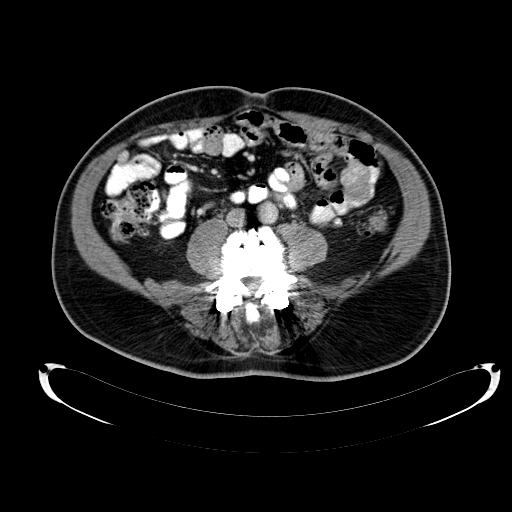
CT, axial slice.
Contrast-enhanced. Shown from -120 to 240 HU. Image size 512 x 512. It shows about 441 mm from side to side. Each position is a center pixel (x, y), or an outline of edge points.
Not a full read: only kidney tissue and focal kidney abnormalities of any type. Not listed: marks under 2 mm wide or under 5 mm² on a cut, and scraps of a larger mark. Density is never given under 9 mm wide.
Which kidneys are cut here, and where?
No kidney is on this slice, which lies less than 3 cm below the level of the kidneys.
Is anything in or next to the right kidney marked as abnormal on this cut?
No.
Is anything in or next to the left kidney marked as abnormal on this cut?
No.